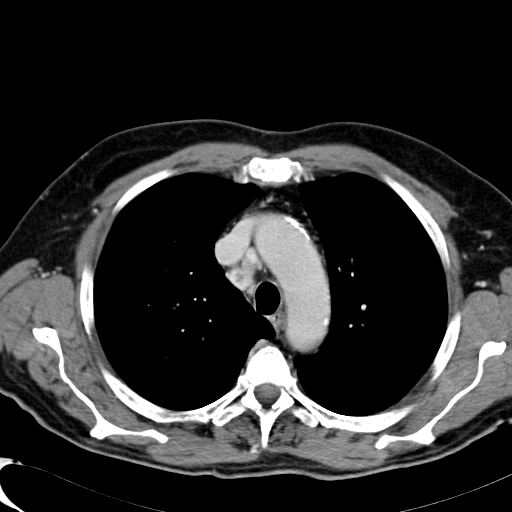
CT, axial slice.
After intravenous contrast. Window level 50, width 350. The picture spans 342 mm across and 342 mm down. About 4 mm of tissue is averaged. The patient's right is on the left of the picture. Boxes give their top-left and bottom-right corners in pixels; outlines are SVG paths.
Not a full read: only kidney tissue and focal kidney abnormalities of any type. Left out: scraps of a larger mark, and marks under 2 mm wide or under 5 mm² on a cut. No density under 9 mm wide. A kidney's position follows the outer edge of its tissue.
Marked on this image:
The slice lies above the level of the kidneys, by about 20 cm; no kidney tissue is cut.